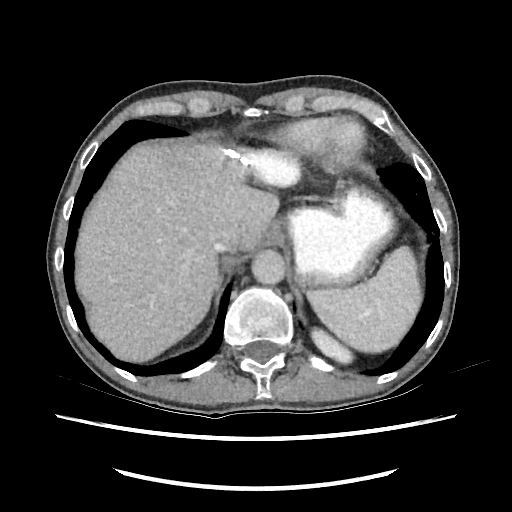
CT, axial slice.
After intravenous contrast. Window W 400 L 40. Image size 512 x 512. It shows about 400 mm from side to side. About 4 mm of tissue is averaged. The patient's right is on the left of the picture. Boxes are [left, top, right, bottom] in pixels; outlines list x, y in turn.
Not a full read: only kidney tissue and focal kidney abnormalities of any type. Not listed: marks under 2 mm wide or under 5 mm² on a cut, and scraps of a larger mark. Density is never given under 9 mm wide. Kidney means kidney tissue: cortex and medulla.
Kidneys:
The right kidney ends at about this level. Left kidney [311, 329, 354, 365]; the slice crosses its upper pole.
The left kidney shows no marked abnormality here.